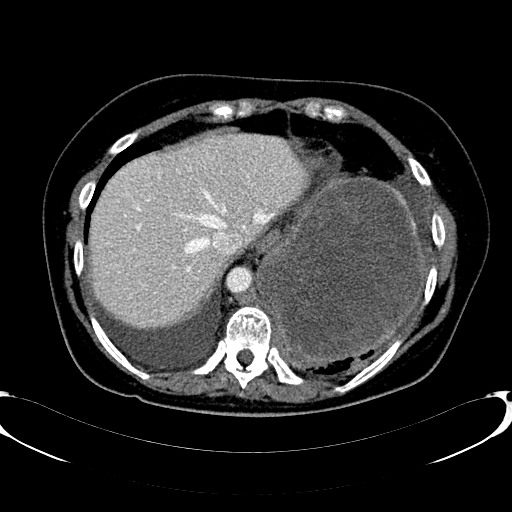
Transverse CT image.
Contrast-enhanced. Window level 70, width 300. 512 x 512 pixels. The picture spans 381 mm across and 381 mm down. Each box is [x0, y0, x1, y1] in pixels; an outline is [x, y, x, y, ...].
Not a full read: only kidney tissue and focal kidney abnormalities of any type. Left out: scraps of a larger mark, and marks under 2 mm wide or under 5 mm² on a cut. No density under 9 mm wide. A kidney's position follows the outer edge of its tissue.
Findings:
No kidney is on this slice, which lies roughly 3 cm above the level of the kidneys.